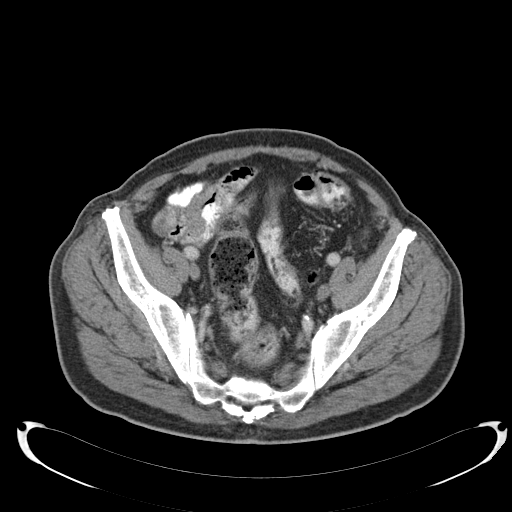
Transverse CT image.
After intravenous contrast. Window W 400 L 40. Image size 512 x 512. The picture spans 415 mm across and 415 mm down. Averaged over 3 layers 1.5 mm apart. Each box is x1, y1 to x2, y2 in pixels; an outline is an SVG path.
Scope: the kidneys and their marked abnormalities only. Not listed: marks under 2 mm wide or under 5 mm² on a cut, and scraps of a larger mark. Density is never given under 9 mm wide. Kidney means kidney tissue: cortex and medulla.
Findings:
This slice is roughly 9 cm below the level of the kidneys and shows no kidney.